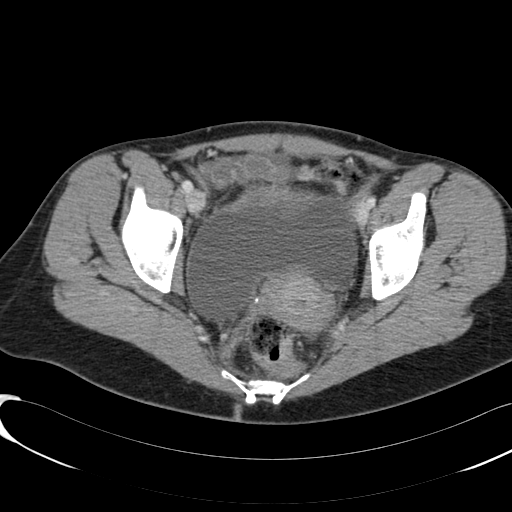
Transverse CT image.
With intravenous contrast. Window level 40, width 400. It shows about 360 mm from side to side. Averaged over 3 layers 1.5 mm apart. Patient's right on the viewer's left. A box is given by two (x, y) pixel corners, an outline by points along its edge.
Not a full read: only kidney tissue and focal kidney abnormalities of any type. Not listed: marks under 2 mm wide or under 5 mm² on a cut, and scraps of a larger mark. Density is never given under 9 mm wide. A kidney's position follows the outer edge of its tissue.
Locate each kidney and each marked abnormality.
No kidney is on this slice, which lies roughly 13 cm below the level of the kidneys.